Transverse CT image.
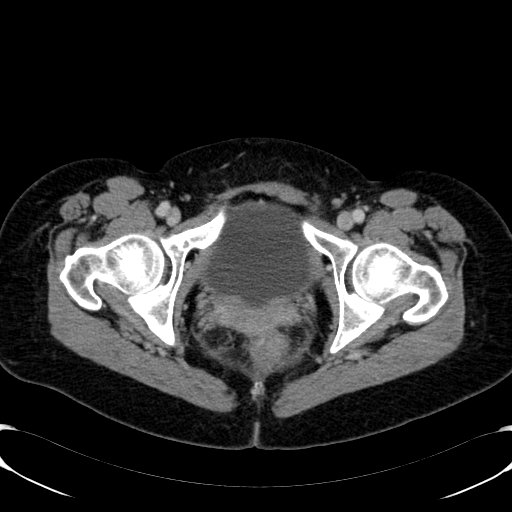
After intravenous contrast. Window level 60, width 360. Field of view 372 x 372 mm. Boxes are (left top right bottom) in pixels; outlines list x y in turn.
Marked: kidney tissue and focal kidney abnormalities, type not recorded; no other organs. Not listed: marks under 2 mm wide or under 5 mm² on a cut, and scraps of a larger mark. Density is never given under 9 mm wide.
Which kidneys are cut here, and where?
The slice lies below the level of the kidneys, by about 16 cm; no kidney tissue is cut.
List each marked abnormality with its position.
None.